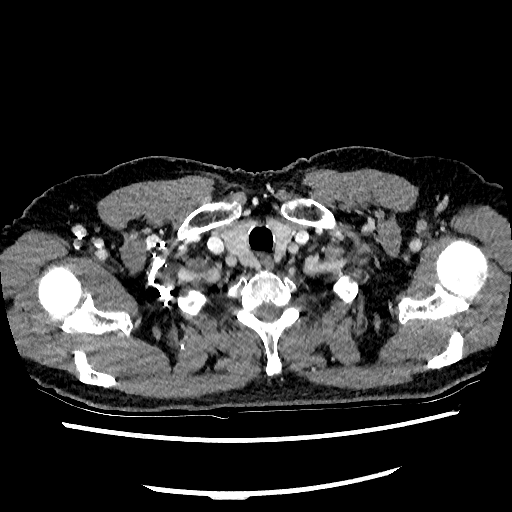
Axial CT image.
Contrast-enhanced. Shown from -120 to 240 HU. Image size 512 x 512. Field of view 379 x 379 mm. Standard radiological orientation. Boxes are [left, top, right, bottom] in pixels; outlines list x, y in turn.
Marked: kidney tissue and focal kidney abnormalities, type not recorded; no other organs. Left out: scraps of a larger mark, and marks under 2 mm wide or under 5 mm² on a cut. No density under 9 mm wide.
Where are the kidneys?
The slice lies above the level of the kidneys, by about 28 cm; no kidney tissue is cut.
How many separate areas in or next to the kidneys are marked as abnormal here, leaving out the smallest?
None.